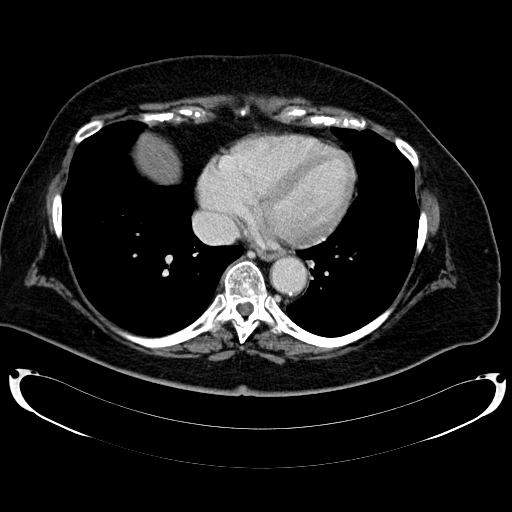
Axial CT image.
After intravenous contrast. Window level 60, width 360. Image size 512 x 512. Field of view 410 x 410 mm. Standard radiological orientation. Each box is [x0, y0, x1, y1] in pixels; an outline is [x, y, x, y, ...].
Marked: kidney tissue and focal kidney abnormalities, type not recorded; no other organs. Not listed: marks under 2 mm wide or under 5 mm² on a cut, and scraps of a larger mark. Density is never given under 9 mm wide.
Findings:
This slice is roughly 12 cm above the level of the kidney and shows no kidney.